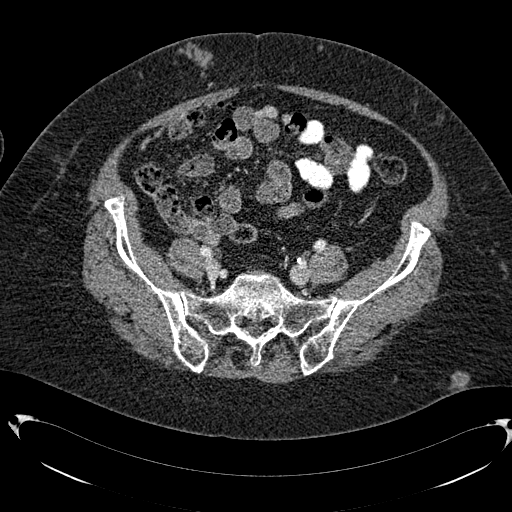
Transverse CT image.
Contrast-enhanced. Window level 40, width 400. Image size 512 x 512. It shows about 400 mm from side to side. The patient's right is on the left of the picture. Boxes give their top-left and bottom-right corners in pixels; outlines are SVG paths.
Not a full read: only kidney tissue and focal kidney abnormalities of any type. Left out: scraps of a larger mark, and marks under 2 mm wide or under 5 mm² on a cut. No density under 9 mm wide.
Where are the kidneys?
This slice is roughly 5 cm below the level of the kidneys and shows no kidney.
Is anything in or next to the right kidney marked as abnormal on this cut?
No.
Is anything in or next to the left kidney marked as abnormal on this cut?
No.